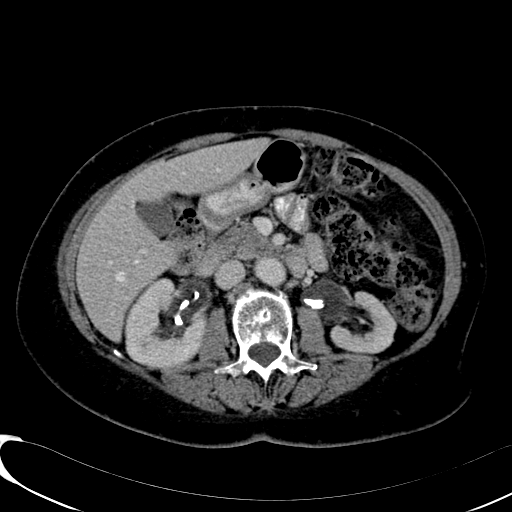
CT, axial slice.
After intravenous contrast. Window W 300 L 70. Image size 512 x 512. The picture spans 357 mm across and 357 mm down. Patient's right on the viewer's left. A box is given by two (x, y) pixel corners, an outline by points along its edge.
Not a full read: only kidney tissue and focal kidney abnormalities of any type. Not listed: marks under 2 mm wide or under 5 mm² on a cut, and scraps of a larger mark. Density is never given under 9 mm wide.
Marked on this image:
Right kidney (124, 276)-(207, 371); the slice crosses its interpolar region. The left renal parenchyma is at (328, 289)-(398, 356), at the level of its interpolar region.
No lesion is recorded in either kidney on this cut.